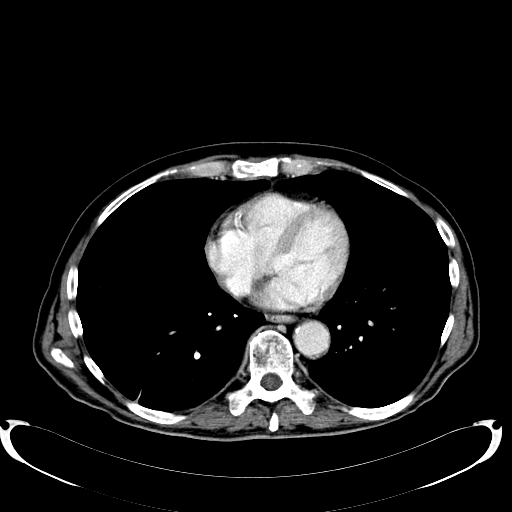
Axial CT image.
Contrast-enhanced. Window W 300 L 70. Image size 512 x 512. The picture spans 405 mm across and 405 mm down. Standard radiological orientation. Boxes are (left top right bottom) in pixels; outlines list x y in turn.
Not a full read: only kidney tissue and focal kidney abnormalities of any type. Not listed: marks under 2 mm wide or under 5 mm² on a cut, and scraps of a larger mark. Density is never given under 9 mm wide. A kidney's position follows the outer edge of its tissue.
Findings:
This slice is about 11 cm above the level of the kidney and shows no kidney.